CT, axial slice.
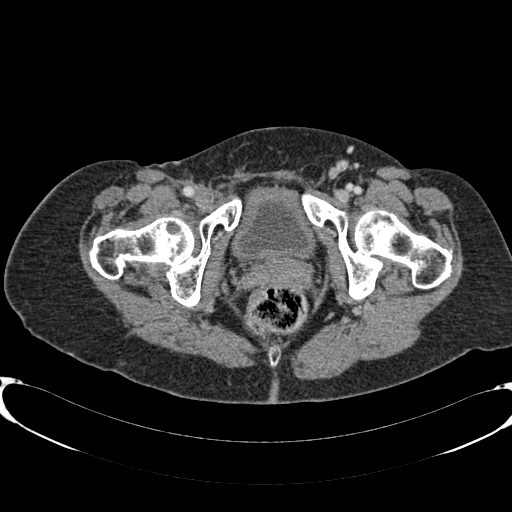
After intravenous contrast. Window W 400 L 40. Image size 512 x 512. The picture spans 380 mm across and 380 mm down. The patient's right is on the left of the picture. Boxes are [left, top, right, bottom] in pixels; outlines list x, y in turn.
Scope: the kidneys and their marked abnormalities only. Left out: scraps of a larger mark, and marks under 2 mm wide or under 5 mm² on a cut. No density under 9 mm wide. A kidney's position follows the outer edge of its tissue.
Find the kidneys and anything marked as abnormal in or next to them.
No kidney is on this slice, which lies roughly 17 cm below the level of the kidneys.